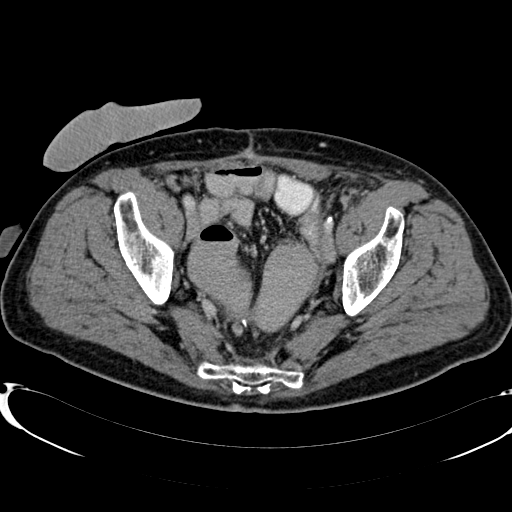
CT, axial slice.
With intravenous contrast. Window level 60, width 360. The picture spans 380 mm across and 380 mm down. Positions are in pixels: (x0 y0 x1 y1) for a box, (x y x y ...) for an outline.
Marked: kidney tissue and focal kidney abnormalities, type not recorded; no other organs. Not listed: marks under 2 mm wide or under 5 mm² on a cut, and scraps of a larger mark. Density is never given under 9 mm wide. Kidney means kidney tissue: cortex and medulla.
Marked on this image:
This slice is about 10 cm below the level of the kidney and shows no kidney.